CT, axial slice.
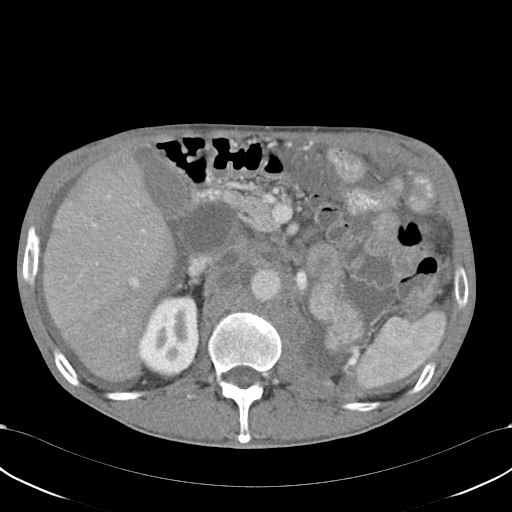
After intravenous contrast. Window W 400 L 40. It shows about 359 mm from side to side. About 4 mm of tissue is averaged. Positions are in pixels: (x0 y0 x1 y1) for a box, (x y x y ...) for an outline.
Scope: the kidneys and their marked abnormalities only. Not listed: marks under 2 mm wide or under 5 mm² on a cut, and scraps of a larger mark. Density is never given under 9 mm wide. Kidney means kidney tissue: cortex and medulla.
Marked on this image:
Right kidney (136 296 200 376), at the level of its upper pole. The left kidney is not seen on this cut.
No focal abnormality is marked in the right kidney on this image.